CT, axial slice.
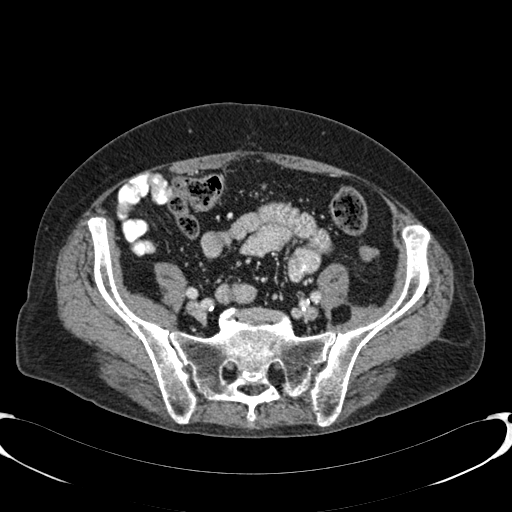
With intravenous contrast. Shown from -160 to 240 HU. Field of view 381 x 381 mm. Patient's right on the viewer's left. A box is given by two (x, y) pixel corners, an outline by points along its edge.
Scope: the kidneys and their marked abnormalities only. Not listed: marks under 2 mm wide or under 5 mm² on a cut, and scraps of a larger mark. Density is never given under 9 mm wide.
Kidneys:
This slice is roughly 5 cm below the level of the kidney and shows no kidney.